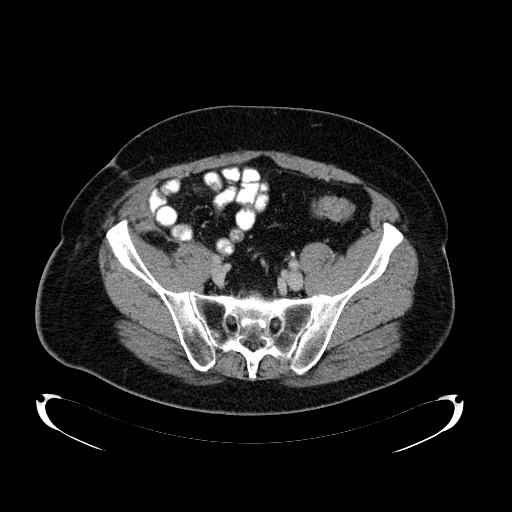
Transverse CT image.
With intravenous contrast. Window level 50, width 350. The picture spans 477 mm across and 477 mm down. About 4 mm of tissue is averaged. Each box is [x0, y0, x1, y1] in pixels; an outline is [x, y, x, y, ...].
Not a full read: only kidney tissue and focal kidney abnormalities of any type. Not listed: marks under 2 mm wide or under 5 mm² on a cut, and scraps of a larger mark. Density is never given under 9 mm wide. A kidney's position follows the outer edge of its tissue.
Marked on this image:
No kidney is on this slice, which lies about 11 cm below the level of the kidneys.